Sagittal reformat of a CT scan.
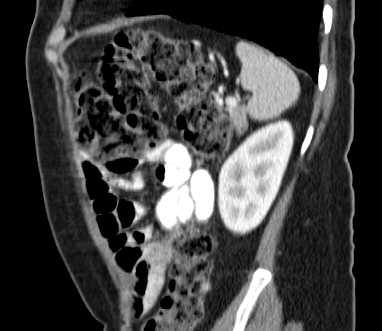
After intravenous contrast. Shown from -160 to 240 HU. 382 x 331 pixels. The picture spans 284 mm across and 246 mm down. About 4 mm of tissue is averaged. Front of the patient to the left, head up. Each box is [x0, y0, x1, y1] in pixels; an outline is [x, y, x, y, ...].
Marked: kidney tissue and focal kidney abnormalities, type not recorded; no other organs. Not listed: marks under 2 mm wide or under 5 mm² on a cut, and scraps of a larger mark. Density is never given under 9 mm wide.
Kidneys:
Left kidney [216, 118, 295, 236].
The left kidney shows no marked focal abnormality here.